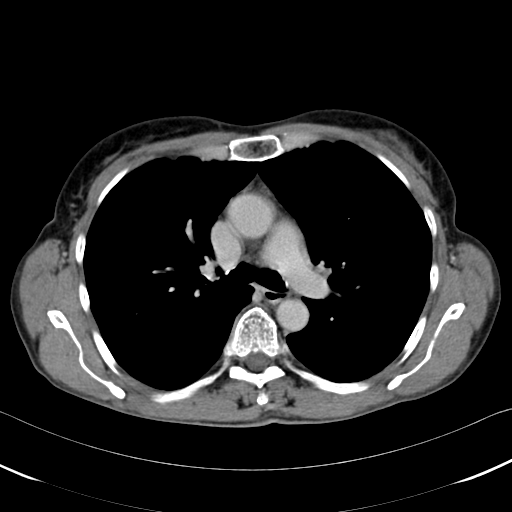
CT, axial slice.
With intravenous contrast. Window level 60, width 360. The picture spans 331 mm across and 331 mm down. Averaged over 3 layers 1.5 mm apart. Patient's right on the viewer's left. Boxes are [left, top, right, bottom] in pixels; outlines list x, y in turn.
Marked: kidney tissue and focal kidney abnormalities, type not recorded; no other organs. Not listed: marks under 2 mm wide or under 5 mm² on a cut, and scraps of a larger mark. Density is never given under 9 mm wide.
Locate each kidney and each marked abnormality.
This slice is roughly 16 cm above the level of the kidneys and shows no kidney.